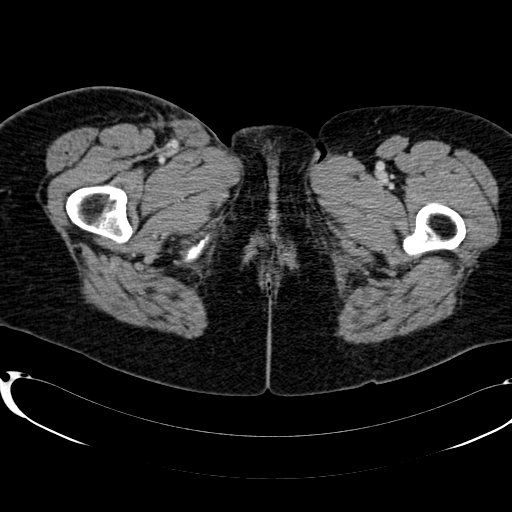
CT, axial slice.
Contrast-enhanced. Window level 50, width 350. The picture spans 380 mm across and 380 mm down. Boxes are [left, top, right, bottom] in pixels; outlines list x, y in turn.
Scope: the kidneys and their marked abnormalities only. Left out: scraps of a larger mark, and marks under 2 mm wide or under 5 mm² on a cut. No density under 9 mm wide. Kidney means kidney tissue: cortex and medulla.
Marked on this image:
This slice is about 21 cm below the level of the kidneys and shows no kidney.